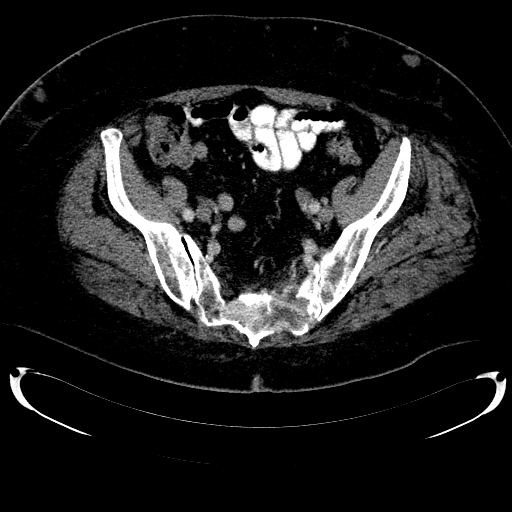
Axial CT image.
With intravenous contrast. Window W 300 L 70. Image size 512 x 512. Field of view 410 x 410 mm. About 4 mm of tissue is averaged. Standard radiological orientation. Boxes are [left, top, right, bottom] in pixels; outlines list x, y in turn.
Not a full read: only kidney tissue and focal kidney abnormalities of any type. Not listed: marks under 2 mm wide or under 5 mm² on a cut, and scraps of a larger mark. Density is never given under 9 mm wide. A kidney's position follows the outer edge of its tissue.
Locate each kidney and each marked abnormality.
No kidney is on this slice, which lies roughly 8 cm below the level of the kidney.